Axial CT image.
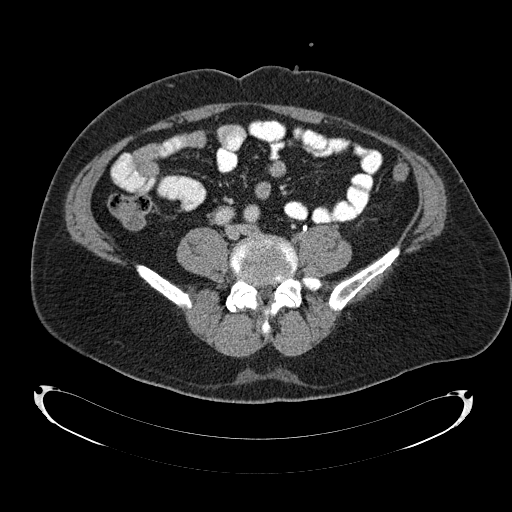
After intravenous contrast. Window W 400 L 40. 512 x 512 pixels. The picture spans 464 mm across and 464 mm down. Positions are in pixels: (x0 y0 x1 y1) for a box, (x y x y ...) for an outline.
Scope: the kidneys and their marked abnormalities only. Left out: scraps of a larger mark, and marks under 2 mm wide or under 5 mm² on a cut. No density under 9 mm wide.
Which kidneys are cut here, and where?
This slice is roughly 4 cm below the level of the kidneys and shows no kidney.
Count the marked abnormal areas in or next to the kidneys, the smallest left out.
None.